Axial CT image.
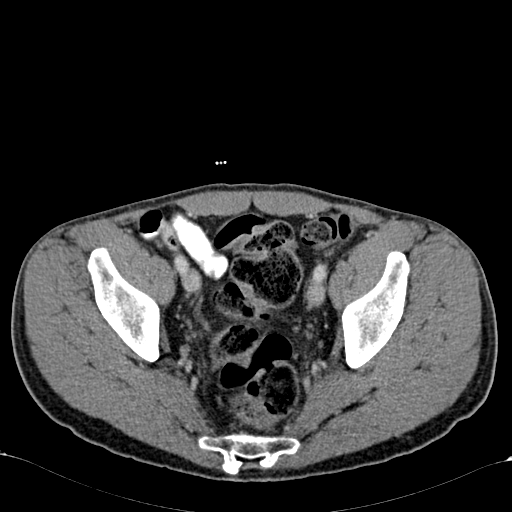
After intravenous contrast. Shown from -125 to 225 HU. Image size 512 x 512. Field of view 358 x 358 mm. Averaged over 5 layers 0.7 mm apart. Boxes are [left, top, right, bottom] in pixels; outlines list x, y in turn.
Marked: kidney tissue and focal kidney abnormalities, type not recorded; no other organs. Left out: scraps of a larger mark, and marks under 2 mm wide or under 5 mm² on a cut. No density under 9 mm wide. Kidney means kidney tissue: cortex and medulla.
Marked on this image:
No kidney is on this slice, which lies about 12 cm below the level of the kidney.